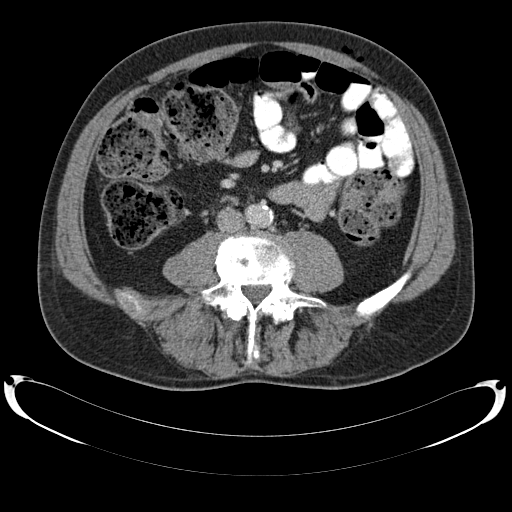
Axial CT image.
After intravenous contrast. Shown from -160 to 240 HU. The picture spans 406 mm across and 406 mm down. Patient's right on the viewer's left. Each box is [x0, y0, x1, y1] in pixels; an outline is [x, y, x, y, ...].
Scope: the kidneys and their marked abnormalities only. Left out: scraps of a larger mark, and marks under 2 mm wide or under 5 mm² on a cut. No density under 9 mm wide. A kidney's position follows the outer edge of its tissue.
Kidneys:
No kidney is on this slice, which lies less than 3 cm below the level of the kidneys.